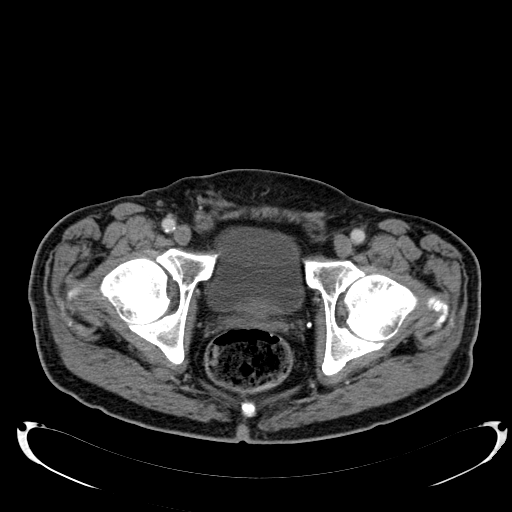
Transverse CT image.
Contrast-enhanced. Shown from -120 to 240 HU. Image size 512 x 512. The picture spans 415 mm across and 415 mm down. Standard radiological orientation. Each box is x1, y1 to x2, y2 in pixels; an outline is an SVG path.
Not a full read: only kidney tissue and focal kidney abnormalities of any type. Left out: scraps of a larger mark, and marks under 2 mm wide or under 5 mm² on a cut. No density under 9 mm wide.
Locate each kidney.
No kidney is on this slice, which lies about 17 cm below the level of the kidneys.
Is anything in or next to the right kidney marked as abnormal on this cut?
No.
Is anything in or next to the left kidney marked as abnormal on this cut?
No.